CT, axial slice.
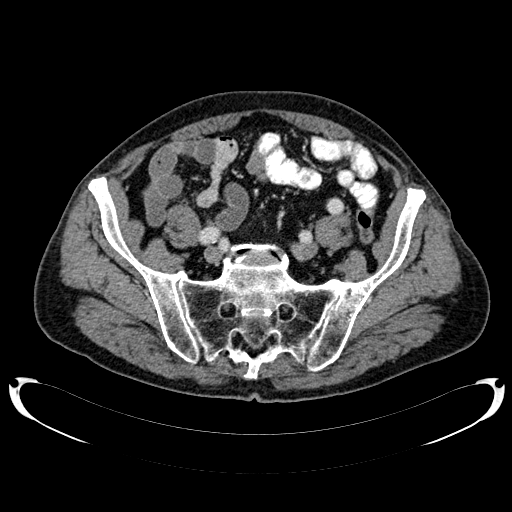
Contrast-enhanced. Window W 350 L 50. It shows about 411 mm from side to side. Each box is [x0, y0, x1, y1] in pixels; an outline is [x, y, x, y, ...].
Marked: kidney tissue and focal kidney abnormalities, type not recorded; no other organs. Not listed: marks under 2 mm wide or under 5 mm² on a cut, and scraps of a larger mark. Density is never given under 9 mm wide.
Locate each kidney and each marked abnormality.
The slice lies below the level of the kidneys, by about 7 cm; no kidney tissue is cut.